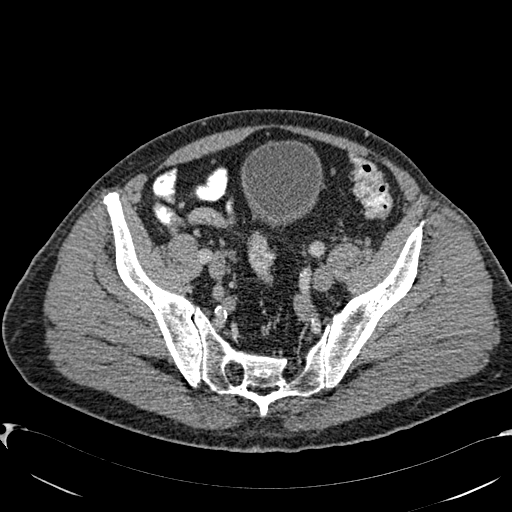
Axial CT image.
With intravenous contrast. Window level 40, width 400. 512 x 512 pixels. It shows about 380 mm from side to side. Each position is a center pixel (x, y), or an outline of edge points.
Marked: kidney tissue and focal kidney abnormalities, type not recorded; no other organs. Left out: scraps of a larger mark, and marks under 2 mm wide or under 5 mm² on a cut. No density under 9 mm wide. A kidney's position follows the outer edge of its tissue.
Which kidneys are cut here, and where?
No kidney is on this slice, which lies about 12 cm below the level of the kidney.
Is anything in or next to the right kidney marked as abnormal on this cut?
No.
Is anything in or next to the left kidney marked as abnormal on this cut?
No.